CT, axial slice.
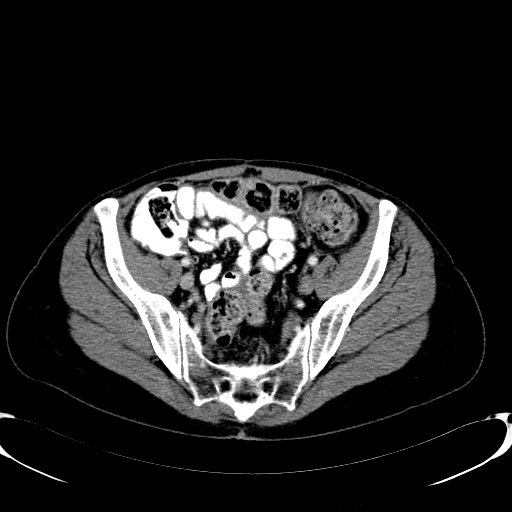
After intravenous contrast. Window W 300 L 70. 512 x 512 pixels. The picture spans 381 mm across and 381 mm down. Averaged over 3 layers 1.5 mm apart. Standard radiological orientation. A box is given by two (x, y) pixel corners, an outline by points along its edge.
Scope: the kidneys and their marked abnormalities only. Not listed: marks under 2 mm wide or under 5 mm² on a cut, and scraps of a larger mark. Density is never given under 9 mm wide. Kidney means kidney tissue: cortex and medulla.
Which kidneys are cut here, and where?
The slice lies below the level of the kidneys, by roughly 11 cm; no kidney tissue is cut.
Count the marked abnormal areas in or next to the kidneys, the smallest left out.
None.